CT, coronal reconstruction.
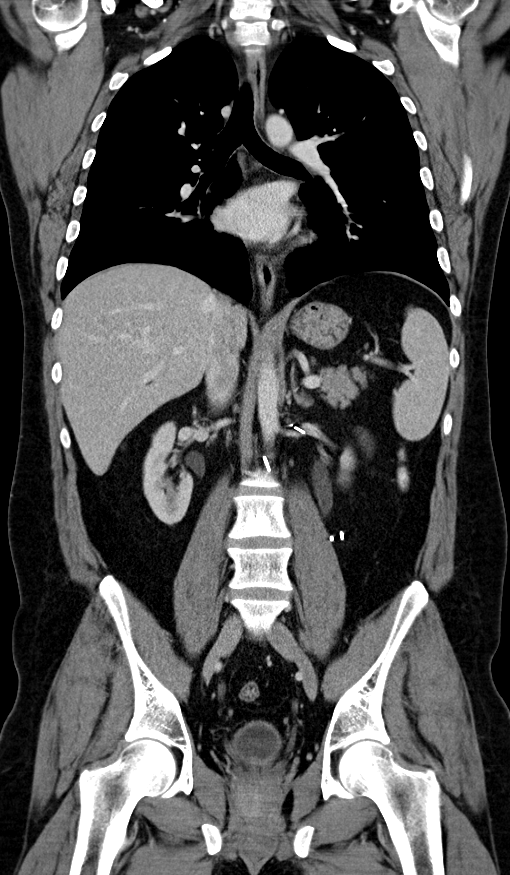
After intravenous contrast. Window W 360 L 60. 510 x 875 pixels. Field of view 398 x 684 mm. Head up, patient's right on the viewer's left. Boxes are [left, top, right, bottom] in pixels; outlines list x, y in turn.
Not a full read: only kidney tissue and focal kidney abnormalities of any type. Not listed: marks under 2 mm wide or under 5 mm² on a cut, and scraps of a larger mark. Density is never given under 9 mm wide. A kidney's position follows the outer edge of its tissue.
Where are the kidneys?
Right kidney [142, 420, 195, 527]. Left kidney tissue: [338, 447, 356, 484].
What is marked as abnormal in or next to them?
No focal abnormality is marked in either kidney on this image.